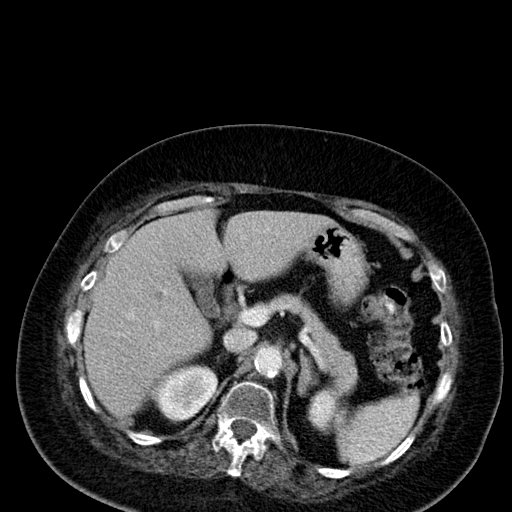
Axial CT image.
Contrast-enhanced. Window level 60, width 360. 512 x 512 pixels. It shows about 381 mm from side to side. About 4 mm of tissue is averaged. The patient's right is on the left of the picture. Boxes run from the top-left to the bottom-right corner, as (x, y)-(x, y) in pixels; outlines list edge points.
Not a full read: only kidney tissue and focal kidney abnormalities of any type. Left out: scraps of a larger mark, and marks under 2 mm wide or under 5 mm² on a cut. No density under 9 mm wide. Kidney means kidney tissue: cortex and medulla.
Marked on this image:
Right kidney (157, 365)-(219, 423), cut through its upper pole. The left renal parenchyma is at (308, 389)-(338, 432); the slice crosses its upper pole.
No focal lesion is recorded in either kidney on this cut.